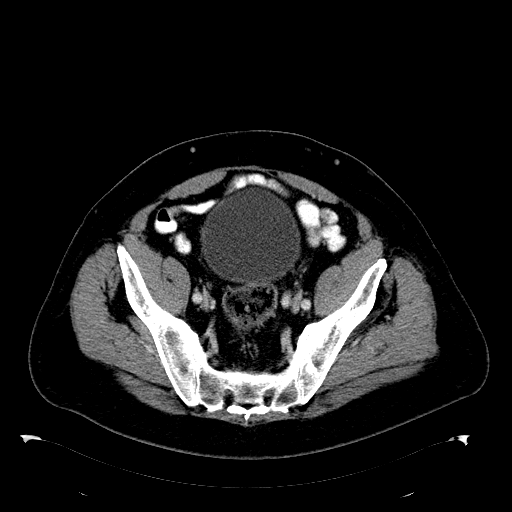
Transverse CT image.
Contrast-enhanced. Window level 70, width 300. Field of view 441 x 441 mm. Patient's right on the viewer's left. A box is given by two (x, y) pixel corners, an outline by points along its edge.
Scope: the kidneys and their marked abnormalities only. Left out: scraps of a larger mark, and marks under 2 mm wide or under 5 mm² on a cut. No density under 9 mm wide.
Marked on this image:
No kidney is on this slice, which lies roughly 12 cm below the level of the kidneys.